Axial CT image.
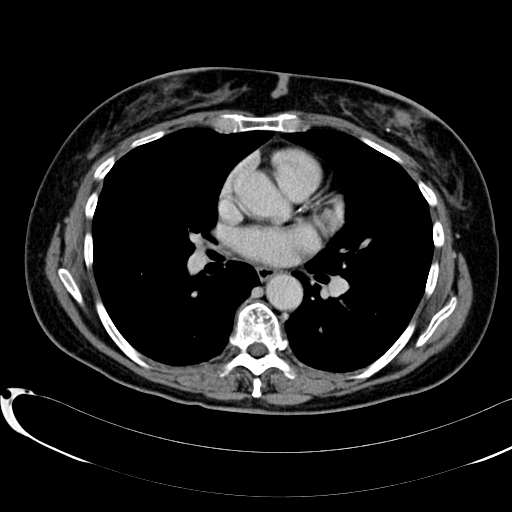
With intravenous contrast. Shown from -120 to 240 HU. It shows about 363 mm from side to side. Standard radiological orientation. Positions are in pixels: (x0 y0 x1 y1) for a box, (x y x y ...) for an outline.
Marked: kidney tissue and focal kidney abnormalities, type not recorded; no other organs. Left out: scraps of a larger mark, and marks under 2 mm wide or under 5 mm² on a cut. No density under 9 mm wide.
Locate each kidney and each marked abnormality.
This slice is about 12 cm above the level of the kidneys and shows no kidney.